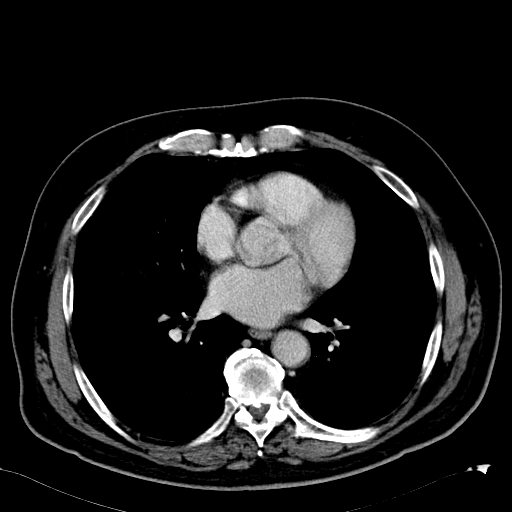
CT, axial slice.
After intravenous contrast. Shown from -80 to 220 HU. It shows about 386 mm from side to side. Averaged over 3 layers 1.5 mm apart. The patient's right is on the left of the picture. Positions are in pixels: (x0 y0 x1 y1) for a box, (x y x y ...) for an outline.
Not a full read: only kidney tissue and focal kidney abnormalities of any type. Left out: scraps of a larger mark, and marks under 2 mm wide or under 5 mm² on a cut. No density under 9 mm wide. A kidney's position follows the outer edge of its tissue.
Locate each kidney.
The slice lies above the level of the kidney, by about 14 cm; no kidney tissue is cut.
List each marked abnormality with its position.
None.